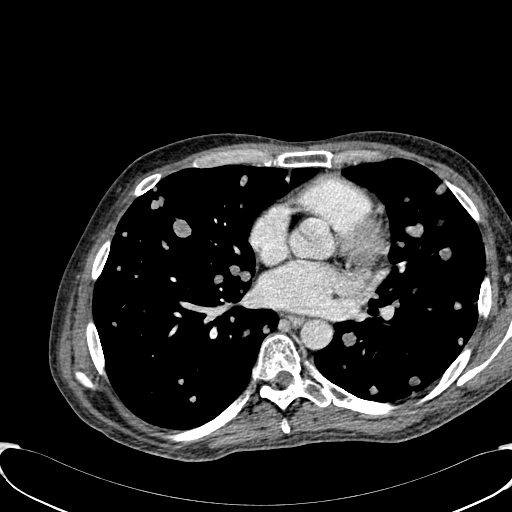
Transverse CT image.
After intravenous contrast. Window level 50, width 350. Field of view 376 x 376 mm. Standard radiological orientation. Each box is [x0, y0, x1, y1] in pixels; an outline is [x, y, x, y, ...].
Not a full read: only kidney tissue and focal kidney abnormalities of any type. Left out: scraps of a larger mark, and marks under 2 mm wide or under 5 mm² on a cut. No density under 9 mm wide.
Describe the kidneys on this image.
No kidney is on this slice, which lies roughly 13 cm above the level of the kidneys.